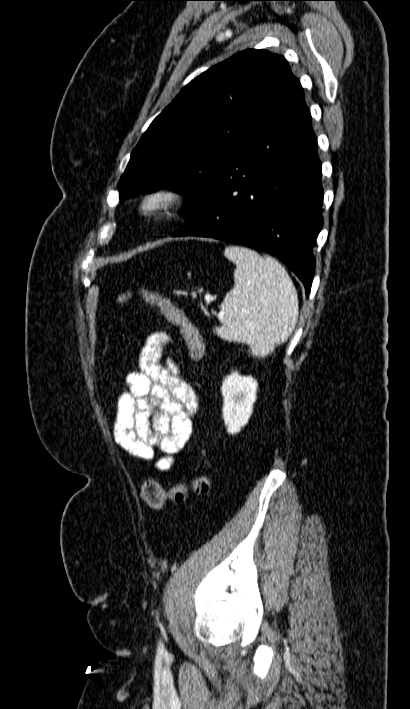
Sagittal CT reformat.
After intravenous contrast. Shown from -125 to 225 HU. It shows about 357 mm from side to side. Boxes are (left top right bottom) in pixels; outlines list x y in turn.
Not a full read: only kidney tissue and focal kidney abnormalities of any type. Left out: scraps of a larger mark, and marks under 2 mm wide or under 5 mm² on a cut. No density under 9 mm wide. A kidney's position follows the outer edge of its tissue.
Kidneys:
Left kidney tissue: (219 372 259 434).
No focal abnormality is marked in the left kidney on this image.